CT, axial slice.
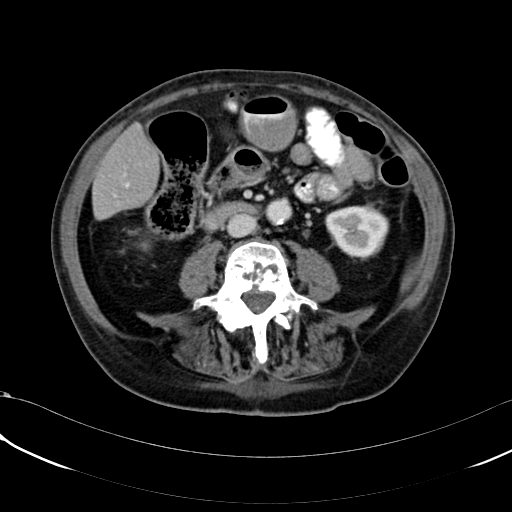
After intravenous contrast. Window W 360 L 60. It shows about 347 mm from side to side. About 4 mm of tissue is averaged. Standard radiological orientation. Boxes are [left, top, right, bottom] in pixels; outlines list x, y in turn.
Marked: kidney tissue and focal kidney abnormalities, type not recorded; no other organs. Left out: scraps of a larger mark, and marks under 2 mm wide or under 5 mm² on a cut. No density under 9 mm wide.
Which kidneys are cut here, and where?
The right renal parenchyma is at [140, 239, 153, 251]. Left kidney [324, 205, 390, 260].
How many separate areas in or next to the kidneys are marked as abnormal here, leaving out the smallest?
None.
No abnormality is recorded in either kidney on this cut.